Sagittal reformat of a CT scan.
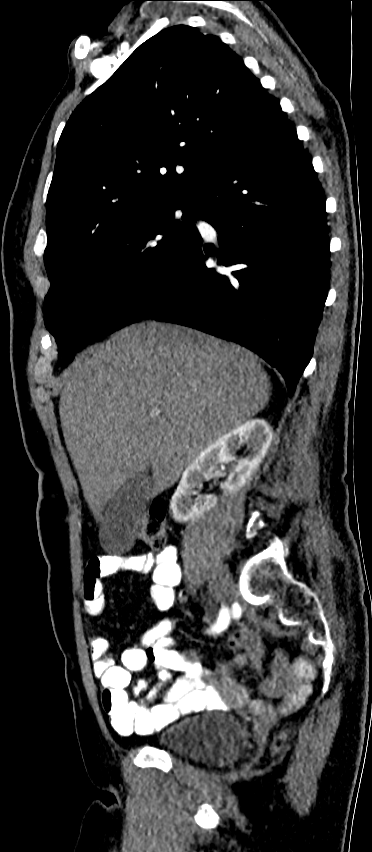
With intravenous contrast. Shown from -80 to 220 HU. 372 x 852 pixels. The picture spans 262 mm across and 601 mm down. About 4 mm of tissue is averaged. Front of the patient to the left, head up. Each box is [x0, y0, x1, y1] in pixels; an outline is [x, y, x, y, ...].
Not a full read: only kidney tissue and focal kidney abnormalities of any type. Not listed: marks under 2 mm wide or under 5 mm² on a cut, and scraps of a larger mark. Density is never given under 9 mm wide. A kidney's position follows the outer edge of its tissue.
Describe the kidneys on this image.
Right kidney tissue: [169, 417, 274, 522].
No focal abnormality is marked in the right kidney on this image.